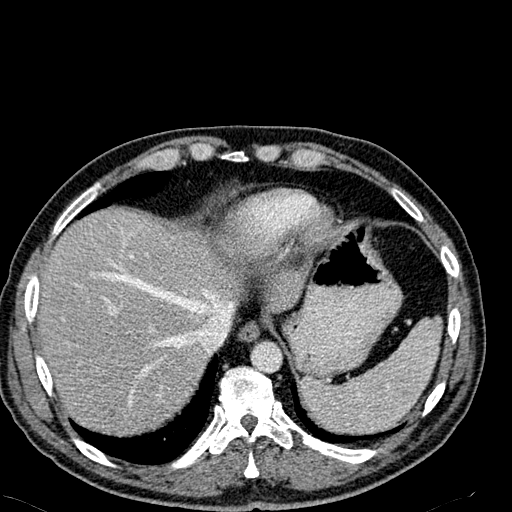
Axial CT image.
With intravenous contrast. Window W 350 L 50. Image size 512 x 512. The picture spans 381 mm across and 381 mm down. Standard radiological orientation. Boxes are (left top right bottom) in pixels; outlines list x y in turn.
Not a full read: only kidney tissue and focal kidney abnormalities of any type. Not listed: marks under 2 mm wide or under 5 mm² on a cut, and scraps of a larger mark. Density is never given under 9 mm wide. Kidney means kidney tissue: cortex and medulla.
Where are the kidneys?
The slice lies above the level of the kidneys, by roughly 5 cm; no kidney tissue is cut.
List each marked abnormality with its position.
None.